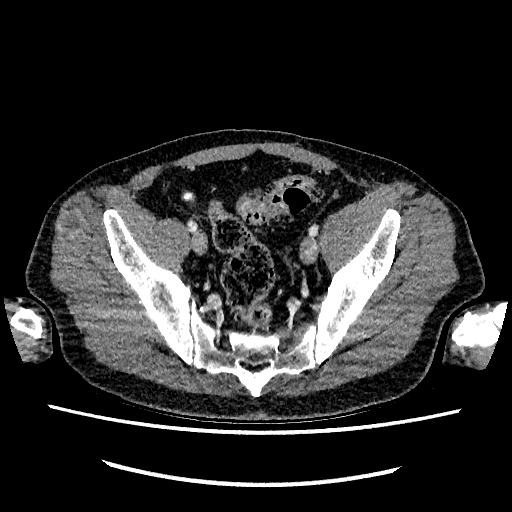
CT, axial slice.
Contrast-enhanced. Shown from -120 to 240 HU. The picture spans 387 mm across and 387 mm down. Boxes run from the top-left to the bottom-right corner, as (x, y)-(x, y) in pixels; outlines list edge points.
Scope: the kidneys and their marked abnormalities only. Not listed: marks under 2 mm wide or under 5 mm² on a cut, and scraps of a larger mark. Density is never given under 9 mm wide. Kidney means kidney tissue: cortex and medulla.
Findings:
This slice is about 13 cm below the level of the kidney and shows no kidney.